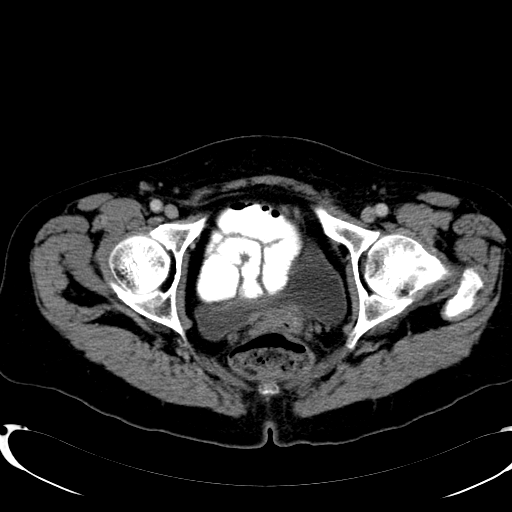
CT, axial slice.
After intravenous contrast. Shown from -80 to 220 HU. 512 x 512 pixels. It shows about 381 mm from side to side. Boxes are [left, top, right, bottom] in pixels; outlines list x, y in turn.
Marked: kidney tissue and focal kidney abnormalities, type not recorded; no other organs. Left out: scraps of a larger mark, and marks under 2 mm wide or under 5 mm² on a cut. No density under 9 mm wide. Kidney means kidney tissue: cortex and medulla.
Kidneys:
This slice is roughly 15 cm below the level of the kidneys and shows no kidney.